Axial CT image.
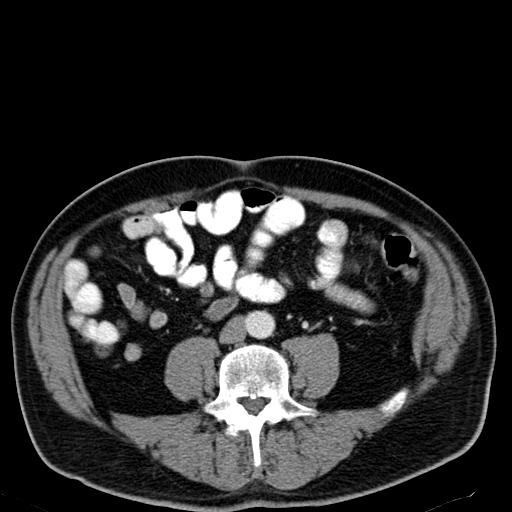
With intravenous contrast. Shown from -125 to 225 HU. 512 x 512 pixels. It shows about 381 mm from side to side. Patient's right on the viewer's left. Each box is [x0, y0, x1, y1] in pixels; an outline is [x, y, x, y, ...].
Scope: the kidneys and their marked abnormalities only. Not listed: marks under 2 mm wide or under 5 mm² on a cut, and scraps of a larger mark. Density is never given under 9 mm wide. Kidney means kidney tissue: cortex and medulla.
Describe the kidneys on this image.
This slice is roughly 4 cm below the level of the kidneys and shows no kidney.